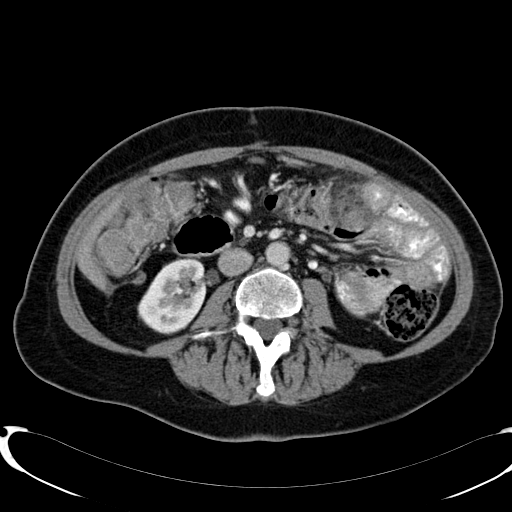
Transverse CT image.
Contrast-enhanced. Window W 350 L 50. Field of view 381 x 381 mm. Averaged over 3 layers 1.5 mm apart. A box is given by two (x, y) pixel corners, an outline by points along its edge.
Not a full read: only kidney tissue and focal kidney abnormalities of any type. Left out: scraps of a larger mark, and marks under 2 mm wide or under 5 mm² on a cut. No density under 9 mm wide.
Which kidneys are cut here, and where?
Right kidney tissue: outline (181, 259) (195, 259) (202, 263) (204, 269) (203, 280) (206, 282) (206, 296) (202, 306) (200, 307) (199, 312) (184, 328) (182, 328) (180, 331) (172, 333) (171, 335) (164, 335) (163, 333) (150, 328) (148, 325) (144, 323) (144, 321) (140, 317) (140, 313) (138, 312) (138, 306) (140, 305) (140, 302) (146, 292) (148, 291) (148, 289) (151, 287) (152, 282) (155, 280) (157, 274) (169, 263), at the level of its lower third. No left kidney on this image.
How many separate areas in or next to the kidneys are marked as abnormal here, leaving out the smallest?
None.
No focal lesion is recorded in the right kidney on this cut.